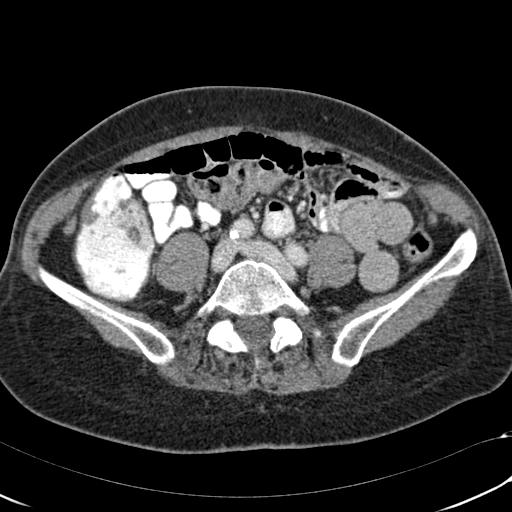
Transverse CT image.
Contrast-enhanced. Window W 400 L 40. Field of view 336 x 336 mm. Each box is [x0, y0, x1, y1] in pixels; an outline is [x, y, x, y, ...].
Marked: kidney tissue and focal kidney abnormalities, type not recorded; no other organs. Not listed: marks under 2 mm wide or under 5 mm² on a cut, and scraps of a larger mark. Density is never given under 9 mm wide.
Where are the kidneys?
The slice lies below the level of the kidneys, by roughly 4 cm; no kidney tissue is cut.
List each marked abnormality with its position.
None.